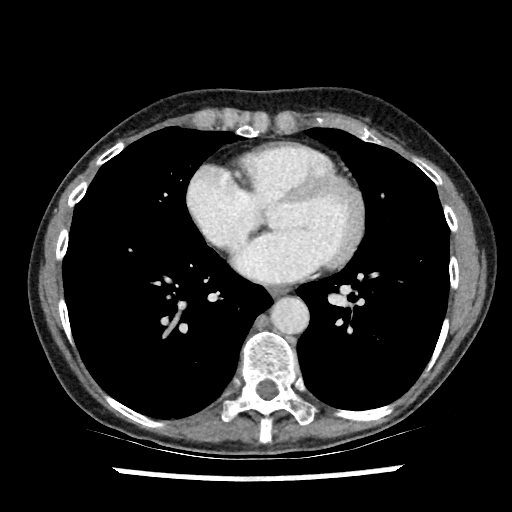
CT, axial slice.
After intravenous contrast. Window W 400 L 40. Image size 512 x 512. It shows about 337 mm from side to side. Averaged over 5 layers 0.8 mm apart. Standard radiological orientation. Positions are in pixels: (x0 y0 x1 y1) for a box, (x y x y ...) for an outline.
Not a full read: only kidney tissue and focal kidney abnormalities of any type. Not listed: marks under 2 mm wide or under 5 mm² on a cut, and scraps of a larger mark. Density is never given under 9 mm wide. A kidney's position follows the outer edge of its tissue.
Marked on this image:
This slice is roughly 9 cm above the level of the kidneys and shows no kidney.